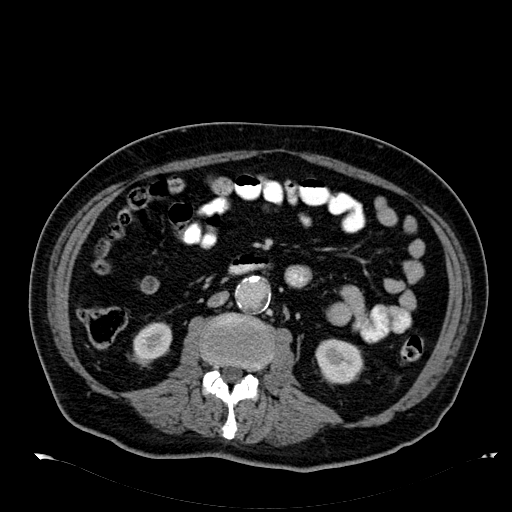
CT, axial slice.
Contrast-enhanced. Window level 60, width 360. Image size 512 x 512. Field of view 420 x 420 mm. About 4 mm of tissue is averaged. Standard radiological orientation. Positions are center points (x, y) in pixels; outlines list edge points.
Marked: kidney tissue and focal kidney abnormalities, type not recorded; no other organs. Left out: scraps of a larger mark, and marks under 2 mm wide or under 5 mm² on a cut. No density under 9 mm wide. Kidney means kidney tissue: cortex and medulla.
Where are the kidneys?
Right kidney tissue: outline (151, 323) (167, 324) (171, 328) (172, 341) (165, 355) (157, 358) (156, 360) (143, 366) (134, 358) (134, 339) (137, 337) (141, 330); the slice crosses its lower third. Left kidney tissue: outline (328, 339) (345, 341) (346, 343) (356, 346) (361, 351) (363, 358) (363, 369) (361, 373) (351, 383) (330, 383) (323, 377) (317, 363) (316, 351) (319, 344) (322, 341), cut through its lower third.
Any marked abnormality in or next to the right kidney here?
No. No focal abnormality is marked in the right kidney on this image.
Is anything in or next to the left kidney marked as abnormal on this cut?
No. No abnormality is recorded in the left kidney on this cut.